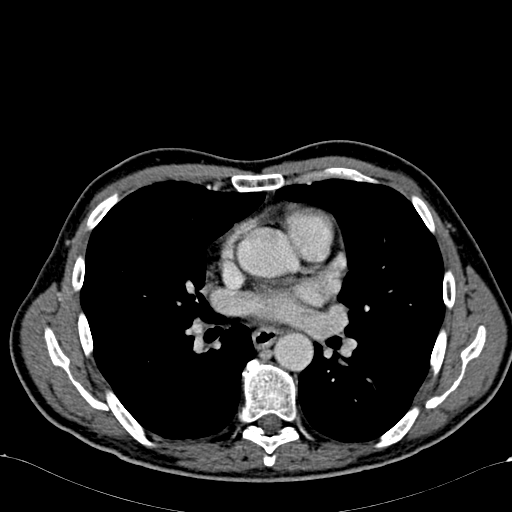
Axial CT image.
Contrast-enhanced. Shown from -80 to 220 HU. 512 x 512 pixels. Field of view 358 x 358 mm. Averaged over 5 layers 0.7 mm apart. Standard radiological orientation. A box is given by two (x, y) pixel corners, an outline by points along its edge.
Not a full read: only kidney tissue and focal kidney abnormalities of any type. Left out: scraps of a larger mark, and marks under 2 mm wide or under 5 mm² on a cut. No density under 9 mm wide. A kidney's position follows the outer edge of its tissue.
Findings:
This slice is roughly 13 cm above the level of the kidney and shows no kidney.